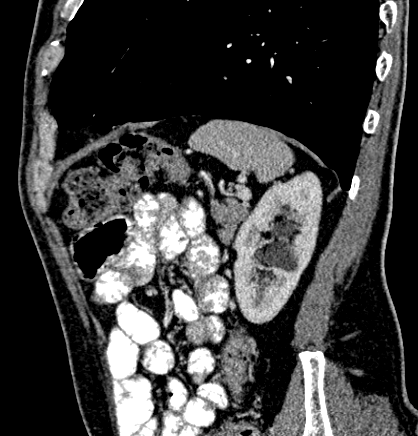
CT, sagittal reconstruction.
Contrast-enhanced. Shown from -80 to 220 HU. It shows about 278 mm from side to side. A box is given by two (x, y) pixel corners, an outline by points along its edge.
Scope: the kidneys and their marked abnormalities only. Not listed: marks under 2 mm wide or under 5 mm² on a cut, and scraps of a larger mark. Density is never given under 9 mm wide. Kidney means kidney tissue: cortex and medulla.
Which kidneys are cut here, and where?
Left kidney tissue: outline (305, 172) (313, 173) (317, 177) (322, 189) (322, 208) (320, 211) (318, 231) (312, 253) (300, 276) (295, 289) (277, 315) (270, 322) (264, 324) (252, 323) (242, 312) (238, 299) (236, 297) (235, 241) (243, 224) (253, 212) (256, 205) (269, 188) (278, 183) (288, 182).
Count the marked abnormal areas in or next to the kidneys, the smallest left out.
One.
Focal lesion of the left kidney, at point (282, 263); drawn on only a few slices.